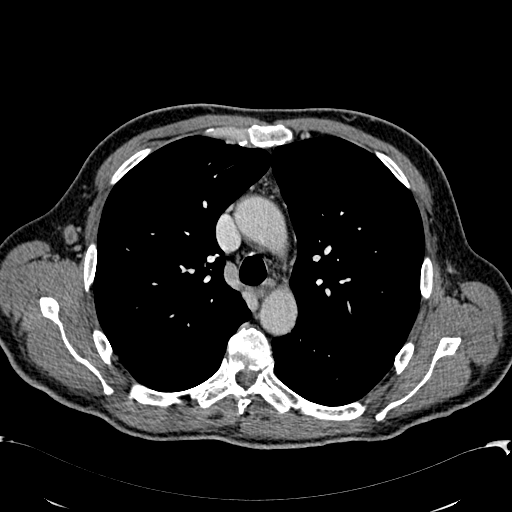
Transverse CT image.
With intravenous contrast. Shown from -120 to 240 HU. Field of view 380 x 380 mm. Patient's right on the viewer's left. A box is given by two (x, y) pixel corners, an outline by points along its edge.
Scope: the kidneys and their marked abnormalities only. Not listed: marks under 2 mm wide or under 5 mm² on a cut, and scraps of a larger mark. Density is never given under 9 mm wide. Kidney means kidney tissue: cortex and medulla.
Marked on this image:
This slice is about 16 cm above the level of the kidneys and shows no kidney.